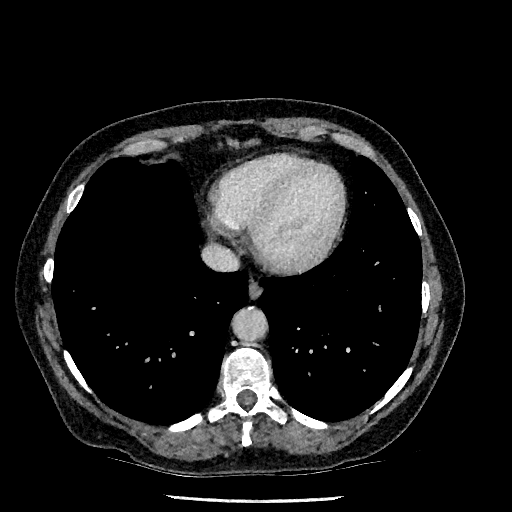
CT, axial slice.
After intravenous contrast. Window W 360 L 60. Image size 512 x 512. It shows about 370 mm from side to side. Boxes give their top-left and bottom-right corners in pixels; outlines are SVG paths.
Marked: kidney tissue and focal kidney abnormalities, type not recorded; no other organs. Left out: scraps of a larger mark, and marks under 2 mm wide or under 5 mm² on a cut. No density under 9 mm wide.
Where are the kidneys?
No kidney is on this slice, which lies about 7 cm above the level of the kidneys.
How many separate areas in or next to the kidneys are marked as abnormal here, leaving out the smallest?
None.